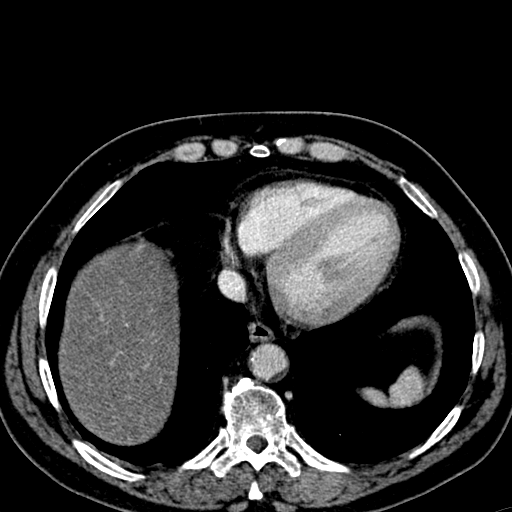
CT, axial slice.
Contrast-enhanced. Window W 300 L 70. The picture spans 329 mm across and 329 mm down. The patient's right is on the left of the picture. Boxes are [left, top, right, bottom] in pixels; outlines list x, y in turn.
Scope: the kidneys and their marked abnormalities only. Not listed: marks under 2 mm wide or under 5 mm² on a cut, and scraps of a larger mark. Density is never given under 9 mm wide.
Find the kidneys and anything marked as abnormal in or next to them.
This slice is roughly 5 cm above the level of the kidneys and shows no kidney.